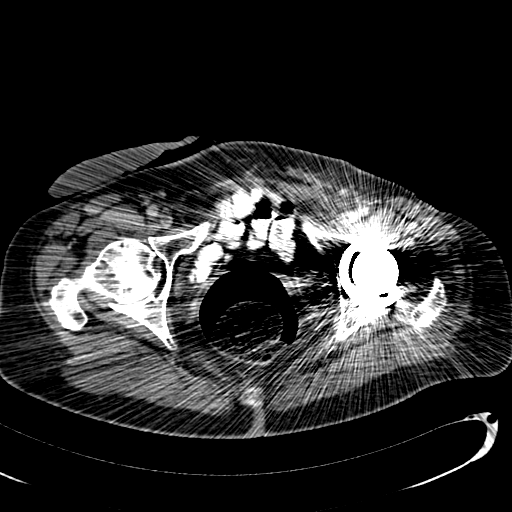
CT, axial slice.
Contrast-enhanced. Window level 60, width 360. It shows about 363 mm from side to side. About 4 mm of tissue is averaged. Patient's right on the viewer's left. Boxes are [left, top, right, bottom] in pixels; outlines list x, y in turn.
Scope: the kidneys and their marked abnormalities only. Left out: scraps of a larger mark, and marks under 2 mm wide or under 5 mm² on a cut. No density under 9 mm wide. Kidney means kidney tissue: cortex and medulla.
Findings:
No kidney is on this slice, which lies about 13 cm below the level of the kidneys.